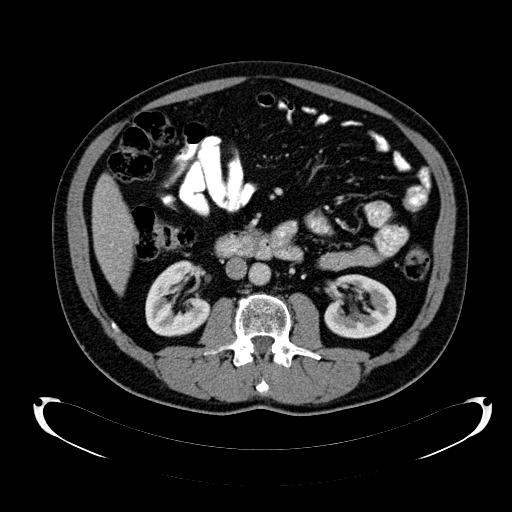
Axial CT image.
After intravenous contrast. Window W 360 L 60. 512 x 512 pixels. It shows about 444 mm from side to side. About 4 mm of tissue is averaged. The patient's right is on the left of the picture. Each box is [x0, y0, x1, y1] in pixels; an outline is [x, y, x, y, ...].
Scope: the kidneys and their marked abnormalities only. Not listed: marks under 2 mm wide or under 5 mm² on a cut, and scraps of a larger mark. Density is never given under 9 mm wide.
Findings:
Right kidney tissue: outline [182, 260, 190, 261, 194, 266, 194, 271, 186, 274, 180, 283, 170, 288, 169, 294, 166, 298, 171, 304, 173, 311, 175, 313, 178, 314, 180, 312, 184, 314, 189, 311, 192, 307, 190, 299, 200, 298, 210, 304, 210, 314, 207, 320, 202, 325, 190, 333, 176, 336, 158, 335, 152, 331, 147, 325, 145, 315, 147, 296, 156, 278, 166, 268], at the level of its interpolar region. Left kidney tissue: outline [346, 275, 367, 276, 367, 278, 376, 280, 388, 288, 395, 298, 396, 314, 394, 320, 381, 333, 367, 338, 356, 339, 337, 335, 327, 326, 325, 322, 325, 313, 327, 308, 332, 303, 337, 304, 340, 307, 341, 312, 347, 318, 353, 315, 356, 317, 359, 315, 368, 315, 373, 310, 374, 307, 372, 304, 371, 296, 365, 290, 359, 289, 356, 286, 349, 283, 337, 283, 338, 278].
No focal abnormality is marked in either kidney on this image.